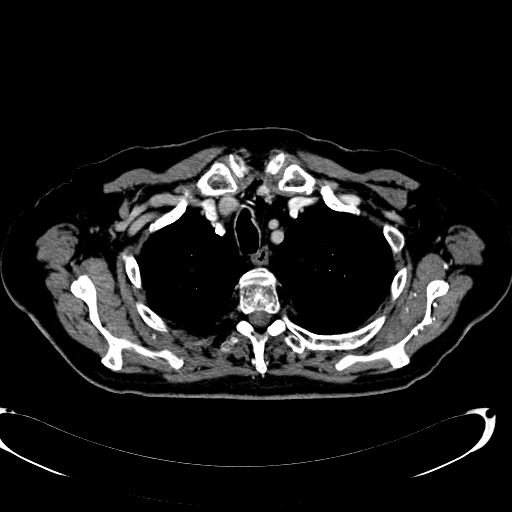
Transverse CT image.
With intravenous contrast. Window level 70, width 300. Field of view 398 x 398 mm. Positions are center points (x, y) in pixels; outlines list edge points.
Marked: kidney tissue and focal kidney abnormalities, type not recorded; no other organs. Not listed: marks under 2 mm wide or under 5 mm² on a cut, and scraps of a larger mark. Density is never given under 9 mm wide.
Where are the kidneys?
This slice is about 22 cm above the level of the kidneys and shows no kidney.
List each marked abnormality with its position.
None.